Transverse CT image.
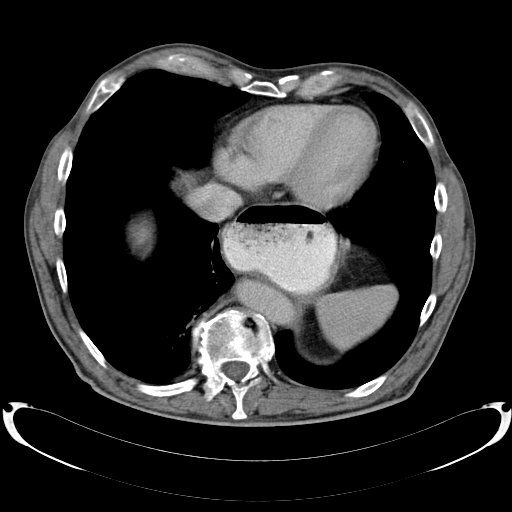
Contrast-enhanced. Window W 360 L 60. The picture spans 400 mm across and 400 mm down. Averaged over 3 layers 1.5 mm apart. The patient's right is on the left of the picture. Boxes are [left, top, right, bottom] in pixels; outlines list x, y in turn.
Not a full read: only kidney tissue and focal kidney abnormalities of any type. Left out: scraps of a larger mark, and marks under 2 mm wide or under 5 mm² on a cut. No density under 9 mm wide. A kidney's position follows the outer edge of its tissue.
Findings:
This slice is less than 3 cm above the level of the kidneys and shows no kidney.